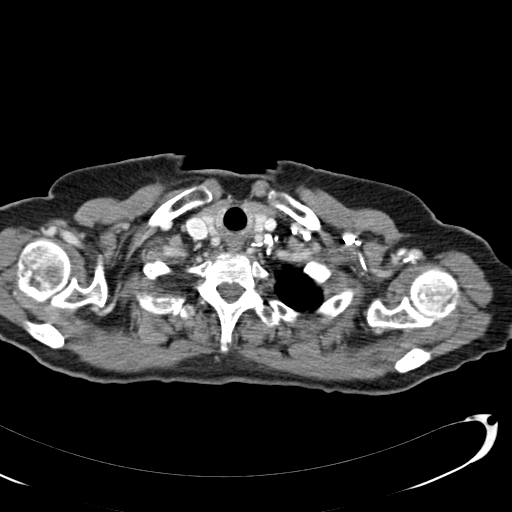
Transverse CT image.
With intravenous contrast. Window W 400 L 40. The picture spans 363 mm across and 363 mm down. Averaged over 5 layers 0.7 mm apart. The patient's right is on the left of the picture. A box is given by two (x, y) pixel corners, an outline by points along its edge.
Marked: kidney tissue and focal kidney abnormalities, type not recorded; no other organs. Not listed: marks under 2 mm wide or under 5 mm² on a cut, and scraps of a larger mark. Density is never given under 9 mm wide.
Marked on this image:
This slice is roughly 26 cm above the level of the kidneys and shows no kidney.